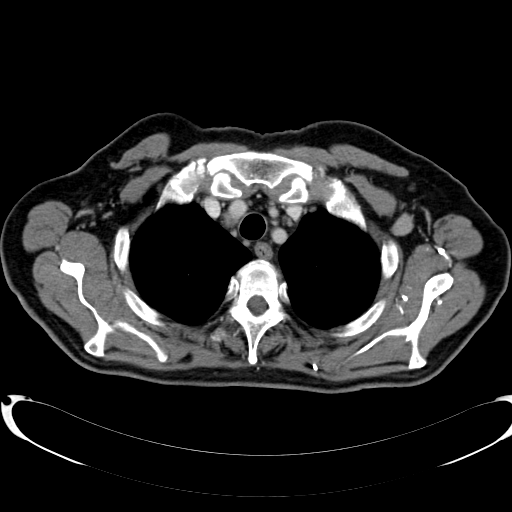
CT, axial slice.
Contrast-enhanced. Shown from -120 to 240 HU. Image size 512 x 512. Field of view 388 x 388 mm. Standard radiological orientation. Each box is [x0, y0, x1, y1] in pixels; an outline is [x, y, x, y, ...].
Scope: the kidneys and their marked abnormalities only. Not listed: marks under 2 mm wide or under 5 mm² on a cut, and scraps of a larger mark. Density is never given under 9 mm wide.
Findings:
No kidney is on this slice, which lies about 26 cm above the level of the kidneys.